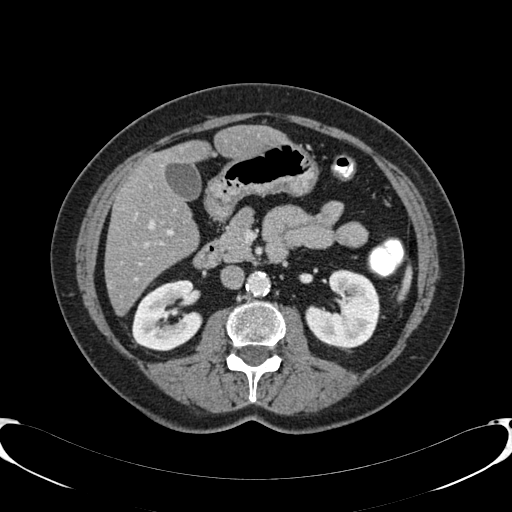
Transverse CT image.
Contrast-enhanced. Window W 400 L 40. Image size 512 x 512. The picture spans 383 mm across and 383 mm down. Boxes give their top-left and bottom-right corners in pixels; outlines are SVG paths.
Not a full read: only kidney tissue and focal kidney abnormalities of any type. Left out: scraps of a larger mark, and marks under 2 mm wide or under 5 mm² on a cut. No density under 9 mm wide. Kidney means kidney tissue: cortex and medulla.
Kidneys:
Right kidney tissue: x1=131 y1=279 x2=204 y2=353; the slice crosses its mid portion. Left kidney x1=304 y1=269 x2=381 y2=349, at the level of its mid portion.
No lesion is recorded in either kidney on this cut.